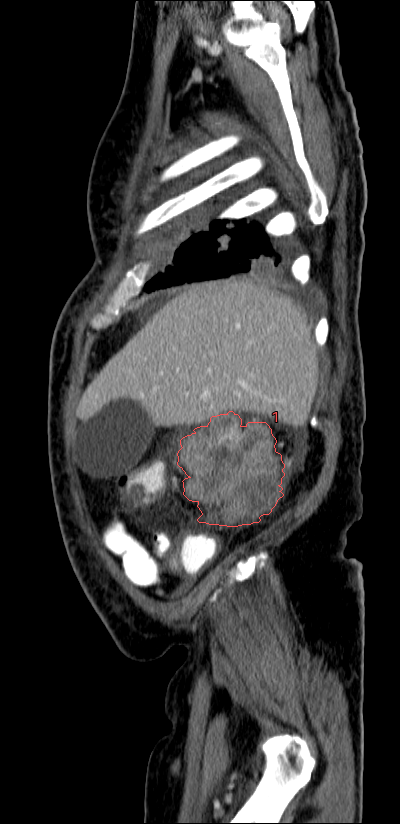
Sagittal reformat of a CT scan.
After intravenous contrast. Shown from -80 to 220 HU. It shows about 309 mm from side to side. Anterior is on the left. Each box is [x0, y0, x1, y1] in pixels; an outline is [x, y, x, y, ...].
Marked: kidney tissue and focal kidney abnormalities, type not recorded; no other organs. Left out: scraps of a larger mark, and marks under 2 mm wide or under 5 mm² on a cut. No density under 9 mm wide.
No right kidney tissue is outlined on this cut, only the abnormality.
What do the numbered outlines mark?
1. Abnormality of the right kidney, 90 x 87 mm, attenuation near 50 HU.